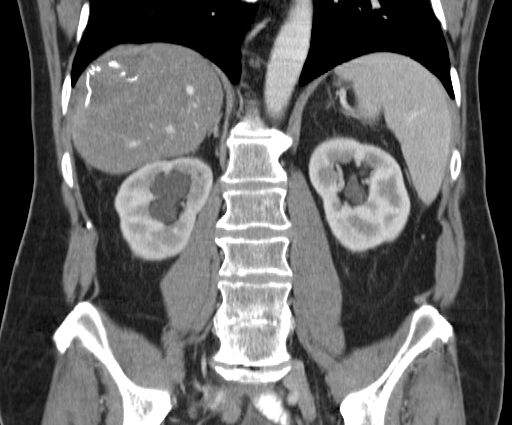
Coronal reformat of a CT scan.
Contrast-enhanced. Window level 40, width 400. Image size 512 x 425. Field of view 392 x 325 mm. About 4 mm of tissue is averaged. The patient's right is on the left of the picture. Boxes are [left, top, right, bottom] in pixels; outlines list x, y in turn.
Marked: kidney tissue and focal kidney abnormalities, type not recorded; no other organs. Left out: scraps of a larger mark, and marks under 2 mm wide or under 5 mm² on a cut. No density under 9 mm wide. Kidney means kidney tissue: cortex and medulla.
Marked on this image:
Right kidney tissue: outline [181, 157, 191, 157, 199, 159, 210, 168, 213, 176, 213, 183, 209, 197, 196, 216, 191, 236, 183, 251, 179, 254, 162, 260, 147, 260, 141, 258, 133, 252, 132, 248, 125, 239, 121, 229, 121, 221, 115, 205, 120, 187, 133, 172, 135, 172, 137, 169, 148, 163, 156, 161, 173, 161]. Left kidney tissue: outline [333, 137, 347, 137, 362, 143, 376, 145, 389, 153, 400, 167, 405, 187, 408, 192, 410, 200, 410, 211, 408, 220, 403, 230, 400, 235, 394, 240, 382, 243, 379, 246, 366, 251, 355, 252, 350, 251, 342, 245, 333, 234, 329, 226, 327, 217, 325, 215, 323, 200, 319, 193, 313, 187, 309, 174, 311, 156, 314, 150, 322, 142].
No focal abnormality is marked in either kidney on this image.